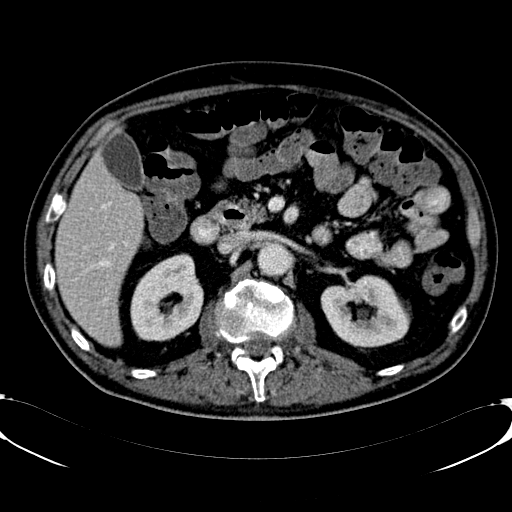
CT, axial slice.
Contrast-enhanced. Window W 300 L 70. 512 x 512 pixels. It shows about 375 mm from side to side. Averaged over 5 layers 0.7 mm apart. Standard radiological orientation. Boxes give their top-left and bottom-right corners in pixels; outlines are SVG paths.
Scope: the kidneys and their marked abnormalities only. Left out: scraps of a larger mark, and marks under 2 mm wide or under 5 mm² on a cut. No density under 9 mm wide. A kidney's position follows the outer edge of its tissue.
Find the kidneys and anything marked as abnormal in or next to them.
Right kidney tissue: x1=128 y1=252 x2=206 y2=343. Left kidney x1=319 y1=273 x2=411 y2=349.
No focal lesion is recorded in either kidney on this cut.